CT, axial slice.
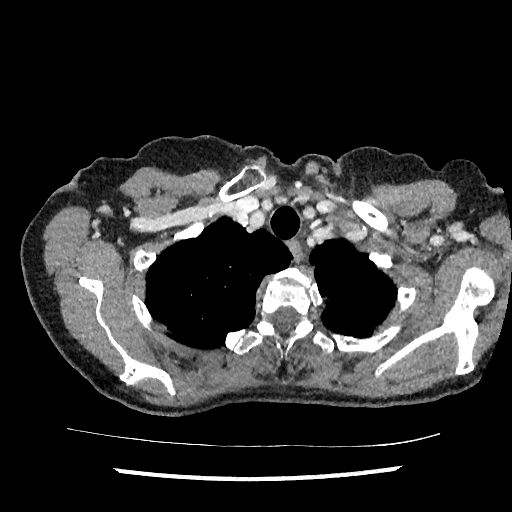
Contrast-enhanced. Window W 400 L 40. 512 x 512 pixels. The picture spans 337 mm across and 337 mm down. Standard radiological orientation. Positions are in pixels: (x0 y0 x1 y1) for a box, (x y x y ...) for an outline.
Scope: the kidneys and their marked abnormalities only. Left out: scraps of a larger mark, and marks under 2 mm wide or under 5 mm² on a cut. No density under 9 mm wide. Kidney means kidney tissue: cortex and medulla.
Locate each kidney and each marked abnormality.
This slice is roughly 25 cm above the level of the kidneys and shows no kidney.